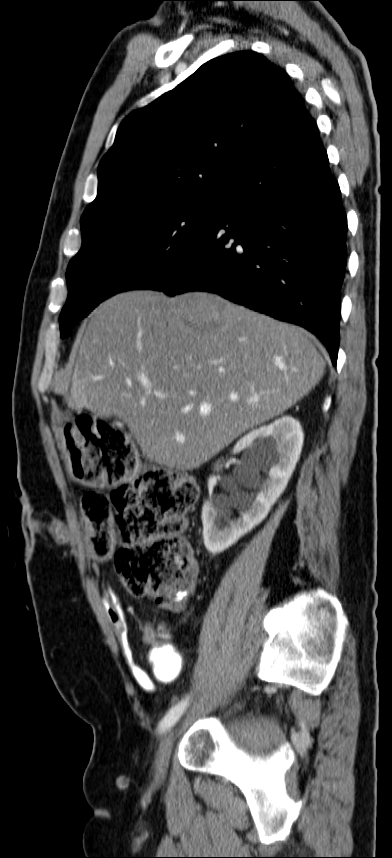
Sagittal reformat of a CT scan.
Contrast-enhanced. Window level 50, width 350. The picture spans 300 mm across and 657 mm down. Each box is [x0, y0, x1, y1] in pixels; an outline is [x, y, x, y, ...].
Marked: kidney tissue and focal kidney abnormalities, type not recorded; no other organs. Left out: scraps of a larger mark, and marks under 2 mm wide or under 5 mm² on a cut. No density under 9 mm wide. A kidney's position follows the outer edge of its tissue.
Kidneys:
The right renal parenchyma is at [200, 412, 306, 556].
No focal abnormality is marked in the right kidney on this image.